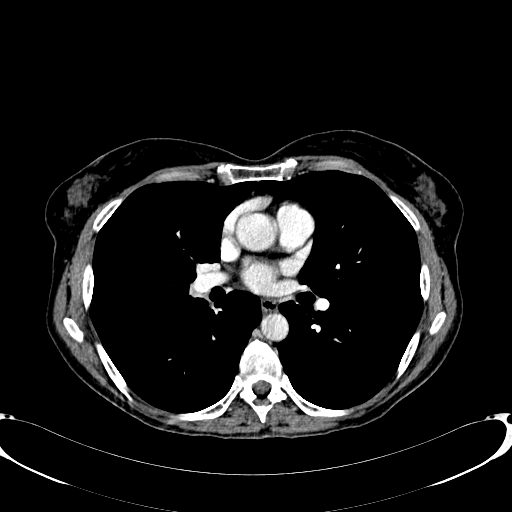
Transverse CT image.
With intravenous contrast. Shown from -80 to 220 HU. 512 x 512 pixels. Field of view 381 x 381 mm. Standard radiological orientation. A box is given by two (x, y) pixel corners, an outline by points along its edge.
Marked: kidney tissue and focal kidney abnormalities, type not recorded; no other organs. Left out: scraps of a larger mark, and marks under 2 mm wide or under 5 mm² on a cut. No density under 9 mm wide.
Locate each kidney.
The slice lies above the level of the kidneys, by about 13 cm; no kidney tissue is cut.
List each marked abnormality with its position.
None.